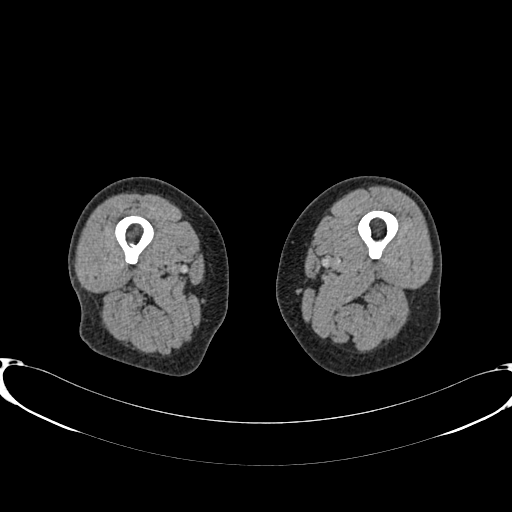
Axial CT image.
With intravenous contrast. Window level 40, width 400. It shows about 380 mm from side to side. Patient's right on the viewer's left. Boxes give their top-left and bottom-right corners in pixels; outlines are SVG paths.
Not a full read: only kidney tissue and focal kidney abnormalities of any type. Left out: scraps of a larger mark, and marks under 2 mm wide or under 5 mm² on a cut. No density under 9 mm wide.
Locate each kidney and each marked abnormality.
The slice lies below the level of the kidneys, by about 38 cm; no kidney tissue is cut.